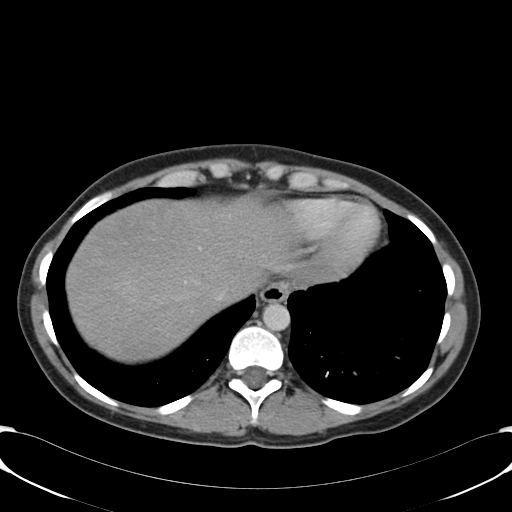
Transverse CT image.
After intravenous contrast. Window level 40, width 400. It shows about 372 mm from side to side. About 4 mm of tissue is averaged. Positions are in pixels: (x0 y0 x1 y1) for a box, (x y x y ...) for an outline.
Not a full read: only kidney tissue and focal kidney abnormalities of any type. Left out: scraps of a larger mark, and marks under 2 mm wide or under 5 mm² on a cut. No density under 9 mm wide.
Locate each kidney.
The slice lies above the level of the kidneys, by less than 3 cm; no kidney tissue is cut.
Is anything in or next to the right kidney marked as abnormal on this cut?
No.
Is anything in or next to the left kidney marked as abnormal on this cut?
No.